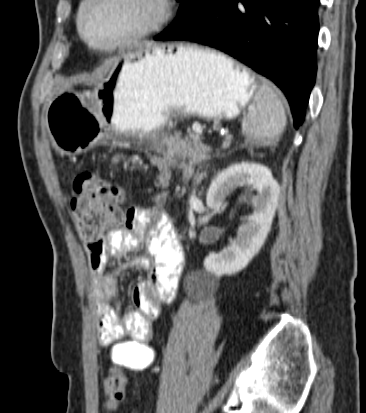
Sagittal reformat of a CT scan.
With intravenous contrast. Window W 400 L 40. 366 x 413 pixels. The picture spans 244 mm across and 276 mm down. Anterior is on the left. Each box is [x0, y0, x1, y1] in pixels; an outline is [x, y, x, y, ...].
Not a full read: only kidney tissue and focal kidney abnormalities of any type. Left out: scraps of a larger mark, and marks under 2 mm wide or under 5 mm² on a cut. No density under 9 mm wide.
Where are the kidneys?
Left kidney tissue: [203, 160, 281, 280].
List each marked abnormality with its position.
25 by 22 mm abnormality of the left kidney, anterior lower pole, at [182, 268, 221, 302]; attenuation near 10 HU, close to water in density.